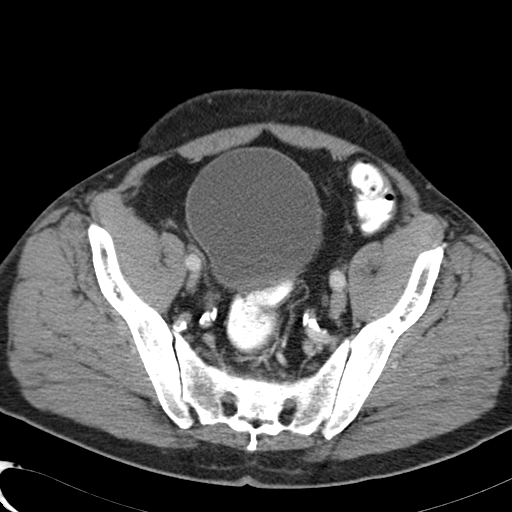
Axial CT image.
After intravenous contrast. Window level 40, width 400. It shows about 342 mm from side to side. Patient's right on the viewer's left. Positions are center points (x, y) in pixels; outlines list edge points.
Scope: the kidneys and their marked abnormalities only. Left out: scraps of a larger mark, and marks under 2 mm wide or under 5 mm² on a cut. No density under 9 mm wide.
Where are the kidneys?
This slice is about 9 cm below the level of the kidneys and shows no kidney.
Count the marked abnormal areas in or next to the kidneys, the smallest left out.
None.